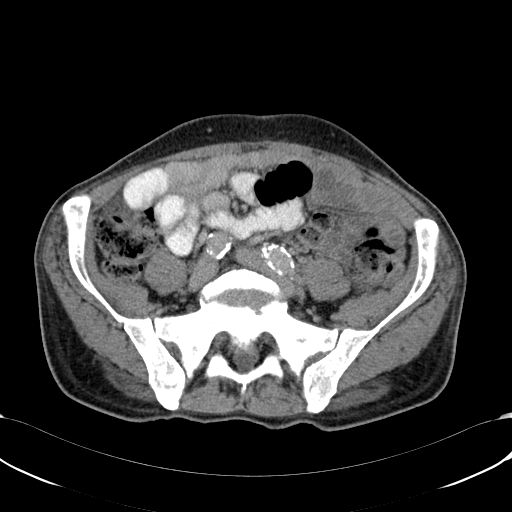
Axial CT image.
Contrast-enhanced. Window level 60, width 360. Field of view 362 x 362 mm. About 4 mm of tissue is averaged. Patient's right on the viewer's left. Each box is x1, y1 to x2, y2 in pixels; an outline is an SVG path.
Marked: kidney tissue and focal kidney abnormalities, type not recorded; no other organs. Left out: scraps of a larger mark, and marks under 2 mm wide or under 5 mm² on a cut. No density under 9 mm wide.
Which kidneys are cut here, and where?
This slice is roughly 5 cm below the level of the kidneys and shows no kidney.
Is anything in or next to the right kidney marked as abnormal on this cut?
No.
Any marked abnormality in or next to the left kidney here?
No.